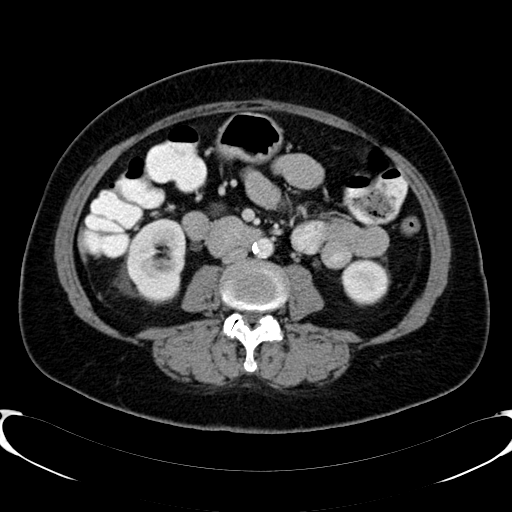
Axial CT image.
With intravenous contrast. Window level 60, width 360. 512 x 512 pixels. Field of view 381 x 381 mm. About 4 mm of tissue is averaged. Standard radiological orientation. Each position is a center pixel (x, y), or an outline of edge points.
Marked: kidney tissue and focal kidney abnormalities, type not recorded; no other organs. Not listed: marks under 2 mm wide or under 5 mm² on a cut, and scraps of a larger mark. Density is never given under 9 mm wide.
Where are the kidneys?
Right kidney tissue: outline (160, 219) (168, 219) (179, 224) (180, 229) (183, 232) (186, 240) (185, 263) (183, 264) (183, 269) (180, 271) (179, 275) (179, 289) (177, 290) (176, 296) (172, 300) (164, 302) (149, 300) (147, 297) (145, 297) (141, 293) (136, 282) (129, 276) (130, 273) (128, 269) (130, 245) (132, 244) (133, 239) (136, 237) (136, 235) (142, 228) (147, 226) (149, 223) (155, 222) (156, 220). Left kidney tissue: outline (356, 261) (371, 261) (376, 263) (377, 265) (382, 266) (386, 270) (388, 278) (387, 292) (380, 300) (375, 302) (374, 304) (357, 304) (345, 292) (343, 284) (344, 270) (351, 263); the slice crosses its lower pole.
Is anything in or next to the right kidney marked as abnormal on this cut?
None to list on this cut.
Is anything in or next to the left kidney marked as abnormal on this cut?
No. The left kidney shows no marked focal abnormality here.